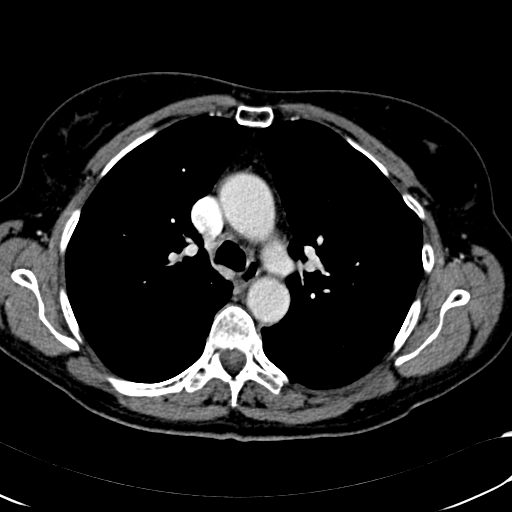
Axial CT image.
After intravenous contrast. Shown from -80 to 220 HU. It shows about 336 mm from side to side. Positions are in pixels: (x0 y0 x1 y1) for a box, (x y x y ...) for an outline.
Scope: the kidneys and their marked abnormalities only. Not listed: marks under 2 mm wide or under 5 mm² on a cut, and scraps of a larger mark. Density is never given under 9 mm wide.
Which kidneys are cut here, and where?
This slice is about 17 cm above the level of the kidneys and shows no kidney.
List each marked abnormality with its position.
None.